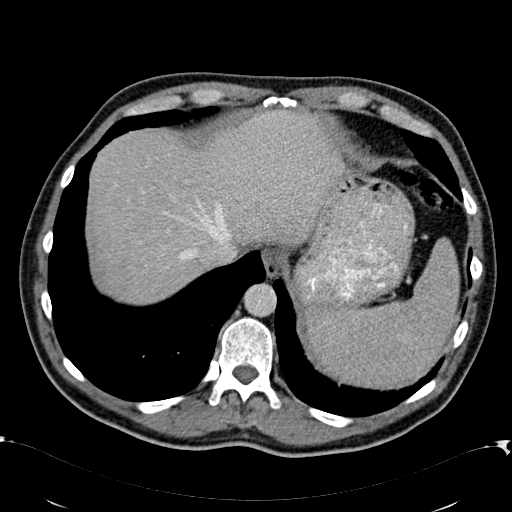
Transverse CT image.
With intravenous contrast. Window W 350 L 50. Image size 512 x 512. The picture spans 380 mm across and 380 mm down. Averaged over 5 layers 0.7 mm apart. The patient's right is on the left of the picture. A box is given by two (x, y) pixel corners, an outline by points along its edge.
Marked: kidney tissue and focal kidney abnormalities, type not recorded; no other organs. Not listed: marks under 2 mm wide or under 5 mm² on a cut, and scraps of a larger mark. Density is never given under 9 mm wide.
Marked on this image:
The slice lies above the level of the kidneys, by less than 3 cm; no kidney tissue is cut.